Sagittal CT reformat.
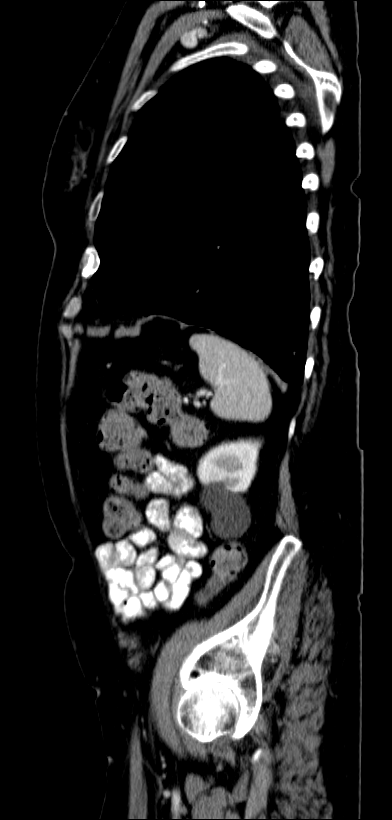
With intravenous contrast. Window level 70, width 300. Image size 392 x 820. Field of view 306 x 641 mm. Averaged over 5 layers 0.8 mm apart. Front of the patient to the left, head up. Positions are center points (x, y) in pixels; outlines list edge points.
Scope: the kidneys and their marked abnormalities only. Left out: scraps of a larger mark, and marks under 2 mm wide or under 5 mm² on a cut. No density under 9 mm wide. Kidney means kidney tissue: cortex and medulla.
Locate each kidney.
Left kidney tissue: outline (241, 440) (259, 442) (260, 444) (258, 453) (258, 462) (256, 465) (256, 473) (244, 496) (240, 497) (235, 492) (229, 491) (225, 487) (225, 484) (223, 482) (213, 482) (210, 485) (203, 487) (197, 472) (200, 460) (210, 450) (223, 443).
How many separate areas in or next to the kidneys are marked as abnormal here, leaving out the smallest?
One.
48 x 34 mm focal abnormality of the left kidney, lower third, outline (221, 481) (225, 483) (225, 486) (230, 491) (236, 492) (249, 505) (250, 524) (245, 533) (241, 537) (237, 537) (234, 539) (222, 539) (217, 537) (211, 522) (213, 519) (212, 513) (207, 507) (199, 502) (202, 489) (204, 487) (210, 484) (211, 482); about 10 HU inside, close to water in density.